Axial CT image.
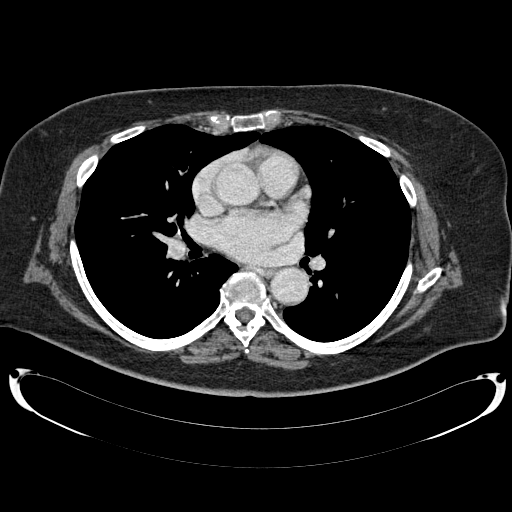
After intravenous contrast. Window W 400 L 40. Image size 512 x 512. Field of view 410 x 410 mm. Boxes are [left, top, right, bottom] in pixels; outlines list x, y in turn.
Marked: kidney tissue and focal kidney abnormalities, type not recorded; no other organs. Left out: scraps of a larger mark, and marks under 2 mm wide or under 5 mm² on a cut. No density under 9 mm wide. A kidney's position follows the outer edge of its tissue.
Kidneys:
The slice lies above the level of the kidney, by about 18 cm; no kidney tissue is cut.